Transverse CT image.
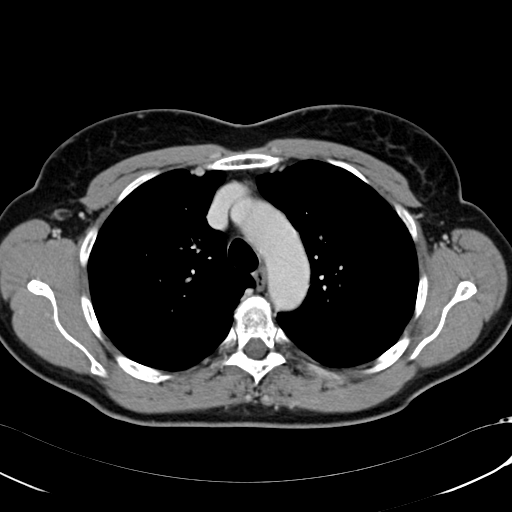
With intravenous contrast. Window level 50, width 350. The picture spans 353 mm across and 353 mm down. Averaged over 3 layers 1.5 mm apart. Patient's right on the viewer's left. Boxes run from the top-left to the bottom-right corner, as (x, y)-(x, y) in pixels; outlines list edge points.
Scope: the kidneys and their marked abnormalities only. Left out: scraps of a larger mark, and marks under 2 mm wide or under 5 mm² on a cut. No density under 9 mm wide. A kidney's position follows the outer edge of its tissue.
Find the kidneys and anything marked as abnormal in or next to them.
The slice lies above the level of the kidneys, by about 19 cm; no kidney tissue is cut.